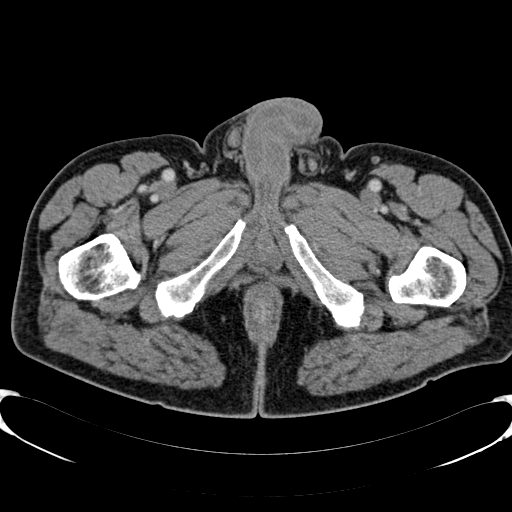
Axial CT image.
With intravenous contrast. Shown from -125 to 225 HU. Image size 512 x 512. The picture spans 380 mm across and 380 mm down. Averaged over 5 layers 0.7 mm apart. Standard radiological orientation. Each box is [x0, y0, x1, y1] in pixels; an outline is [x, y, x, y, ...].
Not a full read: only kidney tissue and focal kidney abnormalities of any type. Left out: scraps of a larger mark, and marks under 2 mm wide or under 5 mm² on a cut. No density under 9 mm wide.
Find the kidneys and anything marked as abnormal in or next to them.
This slice is roughly 22 cm below the level of the kidneys and shows no kidney.